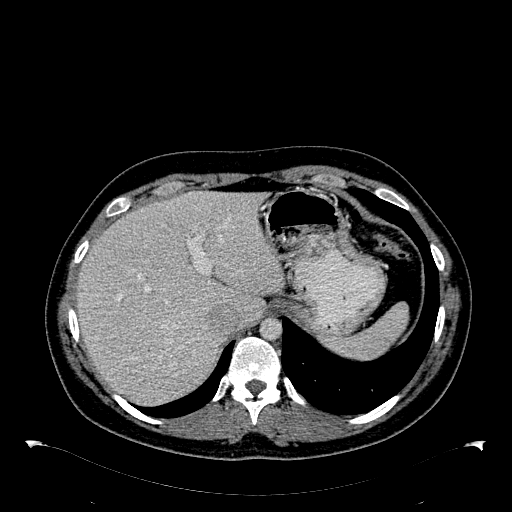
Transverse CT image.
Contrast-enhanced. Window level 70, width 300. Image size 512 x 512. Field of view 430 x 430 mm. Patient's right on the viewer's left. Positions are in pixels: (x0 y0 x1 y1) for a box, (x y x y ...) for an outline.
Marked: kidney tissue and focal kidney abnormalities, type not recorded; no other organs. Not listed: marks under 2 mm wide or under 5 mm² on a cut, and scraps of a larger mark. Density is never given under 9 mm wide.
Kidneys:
This slice is about 3 cm above the level of the kidneys and shows no kidney.